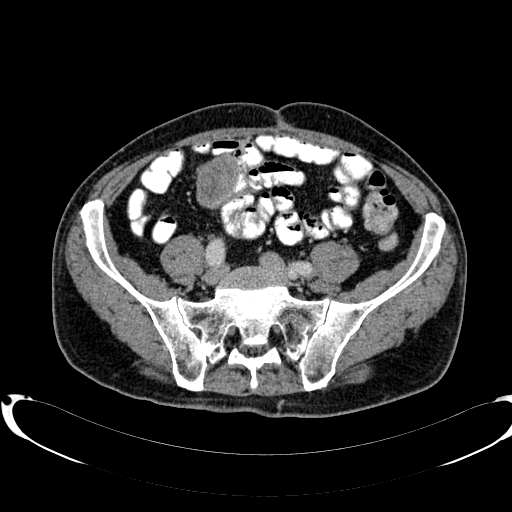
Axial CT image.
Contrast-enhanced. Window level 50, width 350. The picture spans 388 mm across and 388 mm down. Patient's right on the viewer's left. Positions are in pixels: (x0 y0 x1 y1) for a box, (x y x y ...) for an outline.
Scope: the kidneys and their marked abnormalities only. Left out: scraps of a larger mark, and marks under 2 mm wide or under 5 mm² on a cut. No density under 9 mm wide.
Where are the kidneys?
No kidney is on this slice, which lies roughly 6 cm below the level of the kidneys.
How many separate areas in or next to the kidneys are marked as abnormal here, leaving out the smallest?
None.